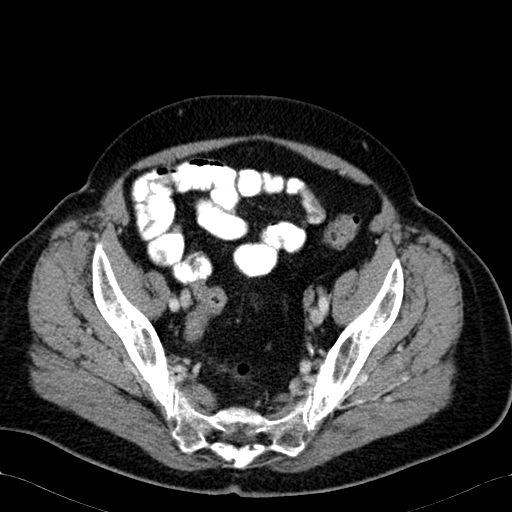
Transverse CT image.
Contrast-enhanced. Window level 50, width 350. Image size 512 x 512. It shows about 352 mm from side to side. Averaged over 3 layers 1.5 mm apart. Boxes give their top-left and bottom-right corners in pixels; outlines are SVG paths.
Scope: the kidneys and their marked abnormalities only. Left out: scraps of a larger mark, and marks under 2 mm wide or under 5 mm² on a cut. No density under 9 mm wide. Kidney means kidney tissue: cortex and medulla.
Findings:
No kidney is on this slice, which lies about 10 cm below the level of the kidney.